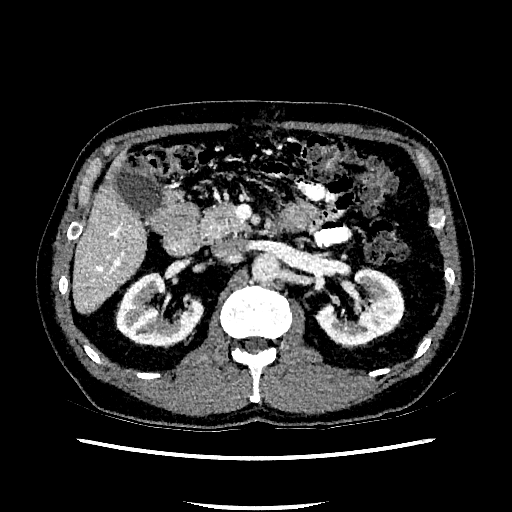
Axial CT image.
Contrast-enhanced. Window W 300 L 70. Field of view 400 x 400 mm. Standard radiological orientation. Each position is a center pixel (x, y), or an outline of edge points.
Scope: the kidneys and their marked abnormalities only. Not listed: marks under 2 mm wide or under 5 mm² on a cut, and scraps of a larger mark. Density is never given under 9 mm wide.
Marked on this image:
Right kidney tissue: outline (150, 274) (160, 275) (164, 283) (164, 291) (157, 292) (152, 297) (151, 301) (148, 303) (148, 306) (154, 308) (157, 311) (160, 319) (160, 317) (171, 321) (178, 319) (180, 314) (187, 309) (188, 303) (192, 300) (200, 301) (202, 305) (202, 315) (200, 320) (193, 327) (192, 332) (186, 338) (180, 340) (177, 343) (170, 344) (169, 346) (140, 344) (120, 332) (118, 327) (116, 326) (116, 314) (118, 313) (120, 302) (122, 301) (125, 292) (143, 276); the slice crosses its mid portion. Left kidney tissue: outline (362, 269) (379, 271) (380, 273) (388, 275) (397, 283) (403, 298) (403, 316) (396, 328) (391, 330) (390, 332) (380, 335) (379, 337) (372, 339) (370, 342) (365, 344) (359, 344) (358, 346) (343, 346) (342, 344) (335, 342) (332, 338) (330, 338) (330, 336) (321, 328) (319, 321) (317, 320) (317, 314) (319, 313) (321, 308) (330, 305) (333, 307) (335, 314) (340, 320) (355, 321) (361, 314) (361, 312) (368, 310) (371, 306) (369, 297) (367, 296) (365, 289) (356, 282) (357, 271), at the level of its mid portion.
No focal abnormality is marked in either kidney on this image.